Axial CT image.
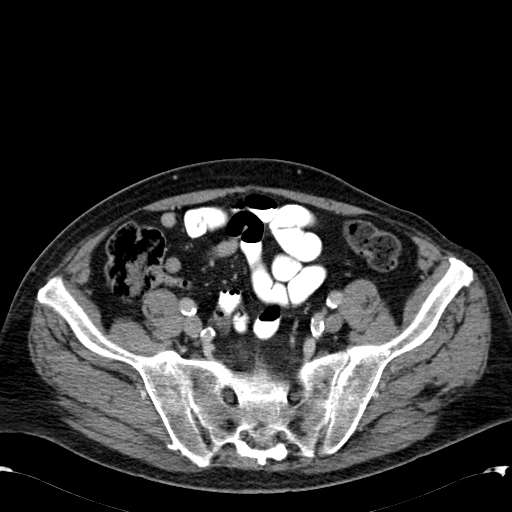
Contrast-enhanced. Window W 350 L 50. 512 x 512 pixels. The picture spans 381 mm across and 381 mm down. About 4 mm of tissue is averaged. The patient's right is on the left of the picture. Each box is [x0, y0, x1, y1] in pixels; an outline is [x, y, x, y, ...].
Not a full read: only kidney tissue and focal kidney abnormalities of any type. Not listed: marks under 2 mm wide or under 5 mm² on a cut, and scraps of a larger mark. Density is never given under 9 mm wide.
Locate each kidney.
The slice lies below the level of the kidneys, by roughly 10 cm; no kidney tissue is cut.
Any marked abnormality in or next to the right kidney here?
No.
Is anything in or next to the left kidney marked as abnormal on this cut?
No.